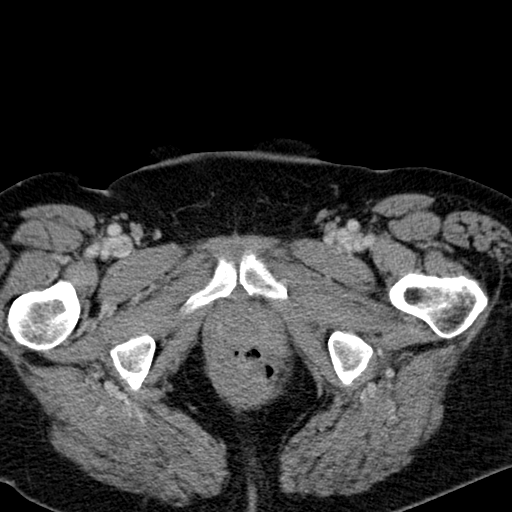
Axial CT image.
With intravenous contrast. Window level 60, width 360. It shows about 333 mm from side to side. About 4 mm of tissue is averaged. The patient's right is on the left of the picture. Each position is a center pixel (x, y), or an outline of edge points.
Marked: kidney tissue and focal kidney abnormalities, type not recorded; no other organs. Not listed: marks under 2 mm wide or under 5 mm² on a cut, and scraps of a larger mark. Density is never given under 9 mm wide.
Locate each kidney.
No kidney is on this slice, which lies about 19 cm below the level of the kidneys.
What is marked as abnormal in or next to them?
None.